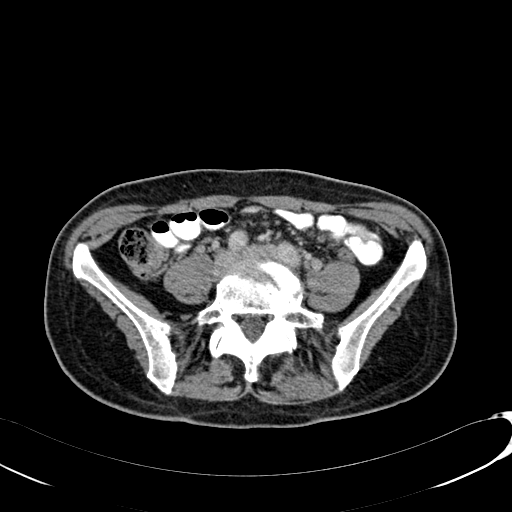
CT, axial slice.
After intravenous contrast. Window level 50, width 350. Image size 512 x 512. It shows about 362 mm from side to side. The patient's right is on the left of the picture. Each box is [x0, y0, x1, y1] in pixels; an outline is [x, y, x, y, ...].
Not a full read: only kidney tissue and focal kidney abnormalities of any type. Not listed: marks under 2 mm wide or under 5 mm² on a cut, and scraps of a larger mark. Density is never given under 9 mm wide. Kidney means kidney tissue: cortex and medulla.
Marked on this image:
The slice lies below the level of the kidneys, by roughly 6 cm; no kidney tissue is cut.